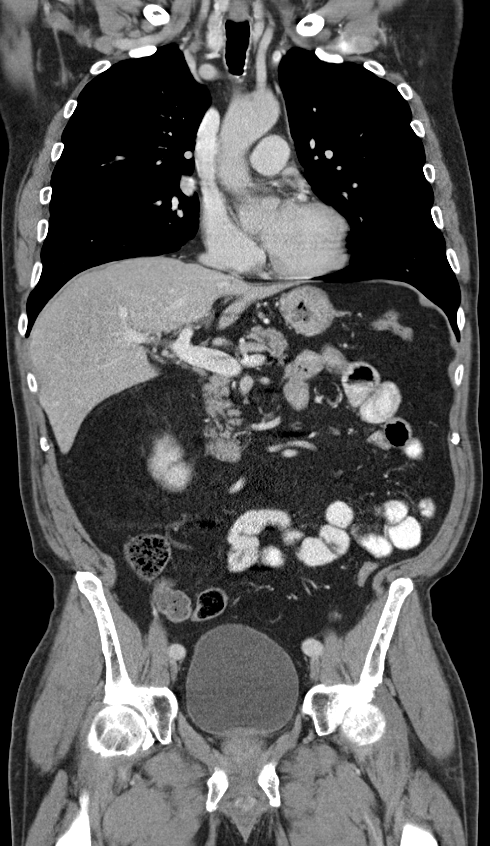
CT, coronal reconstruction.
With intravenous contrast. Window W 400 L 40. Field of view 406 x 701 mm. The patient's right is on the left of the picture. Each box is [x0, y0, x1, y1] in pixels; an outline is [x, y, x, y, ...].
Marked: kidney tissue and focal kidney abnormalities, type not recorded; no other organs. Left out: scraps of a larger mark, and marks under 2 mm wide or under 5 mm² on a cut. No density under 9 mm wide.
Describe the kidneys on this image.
Right kidney tissue: outline [160, 442, 172, 444, 177, 449, 181, 456, 181, 459, 189, 470, 188, 478, 181, 488, 172, 488, 165, 484, 153, 472, 153, 462]. No left kidney on this image.
The right kidney shows no marked focal lesion here.